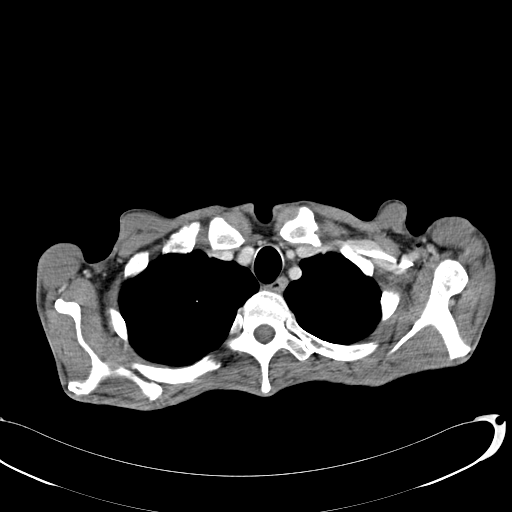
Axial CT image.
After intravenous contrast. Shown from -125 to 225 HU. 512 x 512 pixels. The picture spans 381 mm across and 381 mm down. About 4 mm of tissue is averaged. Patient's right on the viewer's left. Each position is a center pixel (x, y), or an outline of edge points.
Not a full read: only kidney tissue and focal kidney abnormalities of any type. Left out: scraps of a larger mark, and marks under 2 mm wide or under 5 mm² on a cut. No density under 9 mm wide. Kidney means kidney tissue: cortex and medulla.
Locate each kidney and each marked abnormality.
This slice is about 29 cm above the level of the kidney and shows no kidney.